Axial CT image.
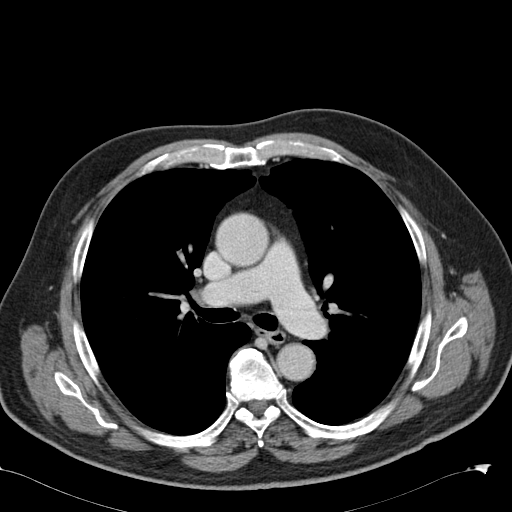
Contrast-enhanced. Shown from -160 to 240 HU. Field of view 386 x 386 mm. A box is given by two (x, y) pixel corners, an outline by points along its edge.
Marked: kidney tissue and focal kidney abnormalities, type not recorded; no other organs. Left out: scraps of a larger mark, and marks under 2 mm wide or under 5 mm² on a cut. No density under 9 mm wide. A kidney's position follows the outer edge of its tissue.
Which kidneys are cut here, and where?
The slice lies above the level of the kidney, by about 19 cm; no kidney tissue is cut.
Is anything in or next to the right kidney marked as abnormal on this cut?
No.
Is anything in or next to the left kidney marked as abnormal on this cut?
No.